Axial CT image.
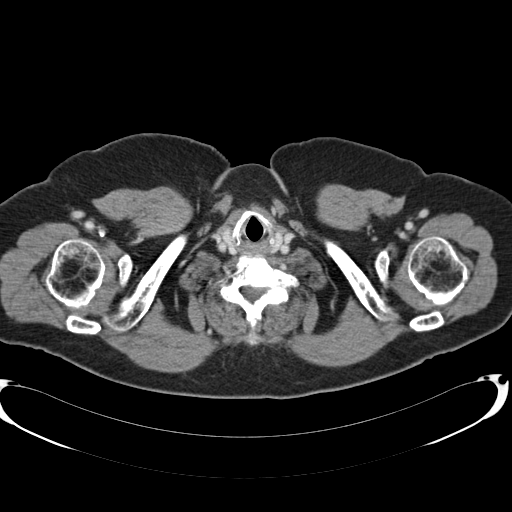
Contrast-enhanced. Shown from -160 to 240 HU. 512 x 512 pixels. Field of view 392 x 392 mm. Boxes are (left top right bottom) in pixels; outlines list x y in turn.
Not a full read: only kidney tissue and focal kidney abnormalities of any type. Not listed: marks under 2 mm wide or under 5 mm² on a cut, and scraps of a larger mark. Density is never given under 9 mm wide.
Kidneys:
No kidney is on this slice, which lies roughly 24 cm above the level of the kidneys.